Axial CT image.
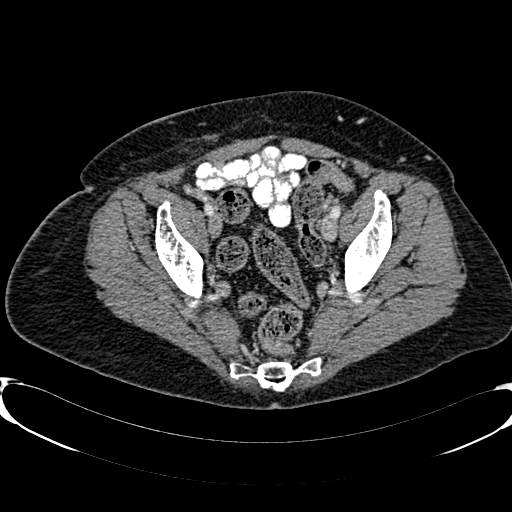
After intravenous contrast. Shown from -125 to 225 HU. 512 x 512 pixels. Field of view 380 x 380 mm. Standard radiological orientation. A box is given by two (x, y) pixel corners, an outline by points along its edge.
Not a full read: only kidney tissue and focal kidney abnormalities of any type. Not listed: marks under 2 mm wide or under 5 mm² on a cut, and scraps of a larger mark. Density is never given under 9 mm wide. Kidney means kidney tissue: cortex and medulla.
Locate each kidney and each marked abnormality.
No kidney is on this slice, which lies about 12 cm below the level of the kidneys.